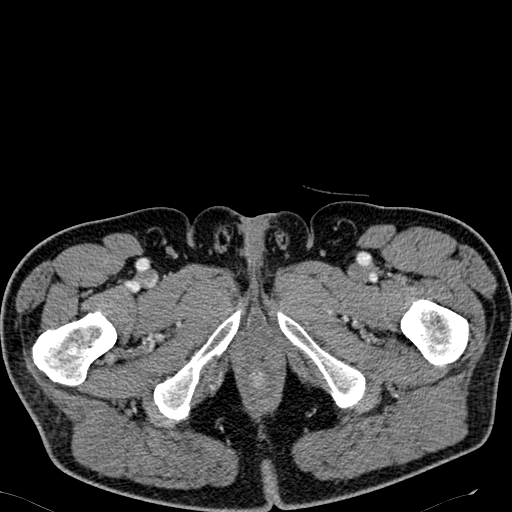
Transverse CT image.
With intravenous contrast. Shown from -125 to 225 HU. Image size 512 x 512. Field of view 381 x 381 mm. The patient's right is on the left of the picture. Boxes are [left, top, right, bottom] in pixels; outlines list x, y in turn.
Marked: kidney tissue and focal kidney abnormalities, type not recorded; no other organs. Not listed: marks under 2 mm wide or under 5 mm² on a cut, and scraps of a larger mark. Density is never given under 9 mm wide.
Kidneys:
No kidney is on this slice, which lies about 25 cm below the level of the kidneys.